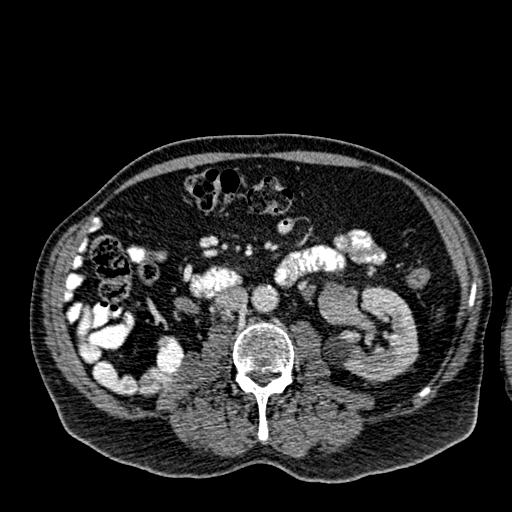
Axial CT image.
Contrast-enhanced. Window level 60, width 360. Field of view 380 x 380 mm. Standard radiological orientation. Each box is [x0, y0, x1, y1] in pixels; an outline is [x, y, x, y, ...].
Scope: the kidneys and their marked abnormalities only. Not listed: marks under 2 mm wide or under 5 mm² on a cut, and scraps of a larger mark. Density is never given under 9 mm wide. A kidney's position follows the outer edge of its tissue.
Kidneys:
The right kidney ends at about this level. Left kidney tissue: outline [368, 288, 386, 288, 396, 293, 403, 299, 411, 311, 417, 331, 418, 356, 415, 363, 403, 373, 388, 380, 367, 380, 356, 375, 343, 366, 350, 357, 353, 349, 352, 344, 345, 338, 339, 336, 344, 331, 355, 331, 359, 333, 361, 335, 361, 347, 364, 352, 371, 357, 373, 357, 379, 352, 386, 351, 390, 344, 391, 331, 393, 333, 393, 332, 393, 324, 387, 315, 375, 314, 373, 311, 368, 309, 371, 307, 367, 306, 371, 304, 369, 303, 365, 303, 362, 297, 362, 293], at the level of its middle third.
Lesion of the left kidney, medial part, 24 by 23 mm, outline [332, 335, 344, 337, 352, 343, 352, 348, 353, 349, 351, 356, 348, 361, 343, 365, 331, 365, 326, 360, 323, 359, 322, 348, 326, 340]; mean about -15 HU, darker than the nearby kidney tissue (about 70 HU).